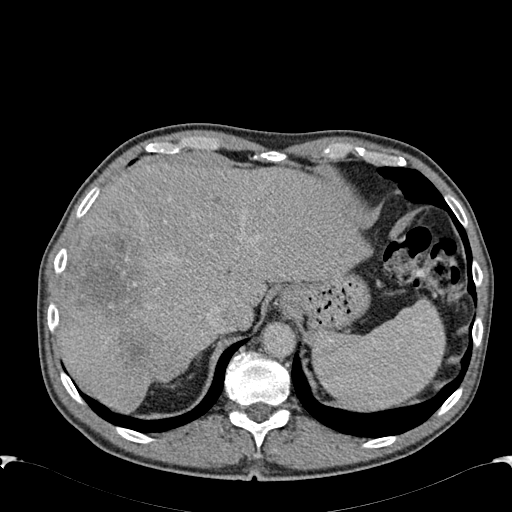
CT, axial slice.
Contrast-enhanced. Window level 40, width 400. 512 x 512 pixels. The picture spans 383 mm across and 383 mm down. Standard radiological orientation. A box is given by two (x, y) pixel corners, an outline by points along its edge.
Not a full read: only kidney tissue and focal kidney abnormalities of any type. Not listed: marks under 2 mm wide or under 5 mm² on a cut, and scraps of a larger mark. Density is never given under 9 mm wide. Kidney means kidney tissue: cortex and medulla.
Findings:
The slice lies above the level of the kidneys, by less than 3 cm; no kidney tissue is cut.